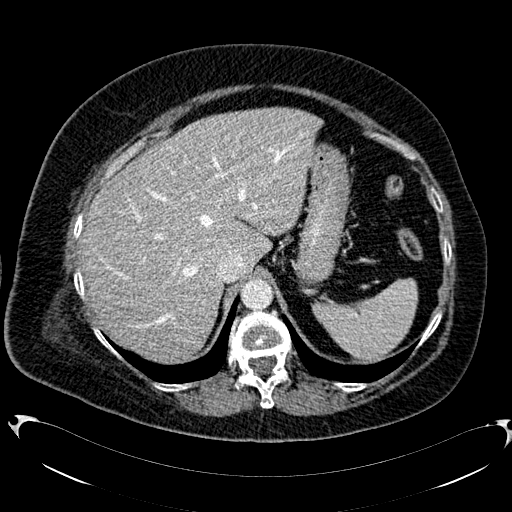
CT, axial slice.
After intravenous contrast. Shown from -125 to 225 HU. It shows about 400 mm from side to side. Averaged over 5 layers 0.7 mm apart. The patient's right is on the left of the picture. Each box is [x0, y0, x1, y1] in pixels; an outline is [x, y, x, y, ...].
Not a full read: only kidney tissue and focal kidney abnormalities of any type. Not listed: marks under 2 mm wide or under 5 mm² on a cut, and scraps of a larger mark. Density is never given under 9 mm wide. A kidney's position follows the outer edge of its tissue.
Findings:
No kidney is on this slice, which lies about 3 cm above the level of the kidneys.